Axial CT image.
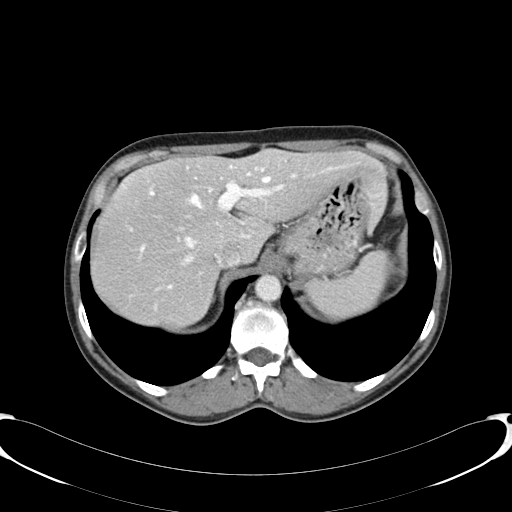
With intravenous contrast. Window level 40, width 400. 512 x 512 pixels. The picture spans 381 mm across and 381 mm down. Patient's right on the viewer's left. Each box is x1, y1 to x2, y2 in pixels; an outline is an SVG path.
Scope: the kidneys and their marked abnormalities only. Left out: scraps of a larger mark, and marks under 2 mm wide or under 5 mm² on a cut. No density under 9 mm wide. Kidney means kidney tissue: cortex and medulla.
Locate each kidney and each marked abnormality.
The slice lies above the level of the kidneys, by less than 3 cm; no kidney tissue is cut.